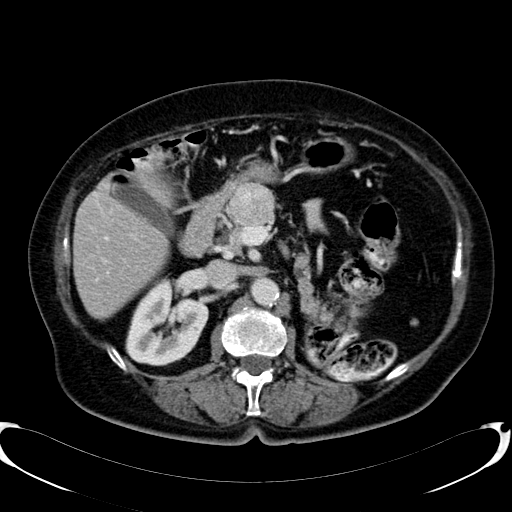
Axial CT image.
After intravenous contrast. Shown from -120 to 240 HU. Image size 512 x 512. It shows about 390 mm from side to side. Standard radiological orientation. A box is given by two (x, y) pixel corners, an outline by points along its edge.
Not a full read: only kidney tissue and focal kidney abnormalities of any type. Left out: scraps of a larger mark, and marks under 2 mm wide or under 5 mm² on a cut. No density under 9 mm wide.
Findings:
The right renal parenchyma is at (125, 279)-(211, 367). The left kidney is absent.
Abnormality of the right kidney, at (193, 326)-(199, 332); smaller than 5 mm in this plane.